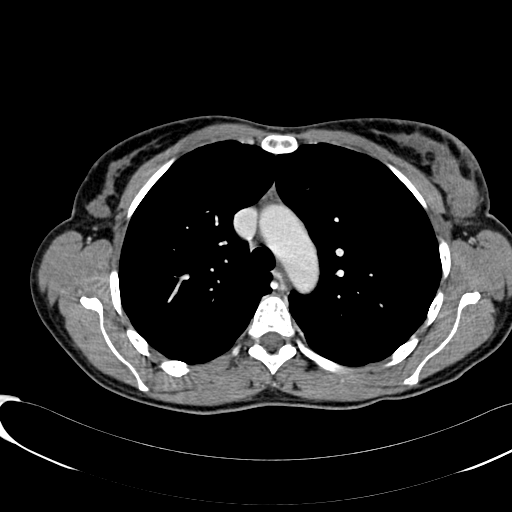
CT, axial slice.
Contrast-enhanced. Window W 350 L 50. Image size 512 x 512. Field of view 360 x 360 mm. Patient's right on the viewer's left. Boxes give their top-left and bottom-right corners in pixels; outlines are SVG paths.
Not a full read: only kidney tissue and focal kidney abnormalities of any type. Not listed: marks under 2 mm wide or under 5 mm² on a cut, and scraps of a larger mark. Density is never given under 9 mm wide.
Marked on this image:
No kidney is on this slice, which lies roughly 17 cm above the level of the kidneys.